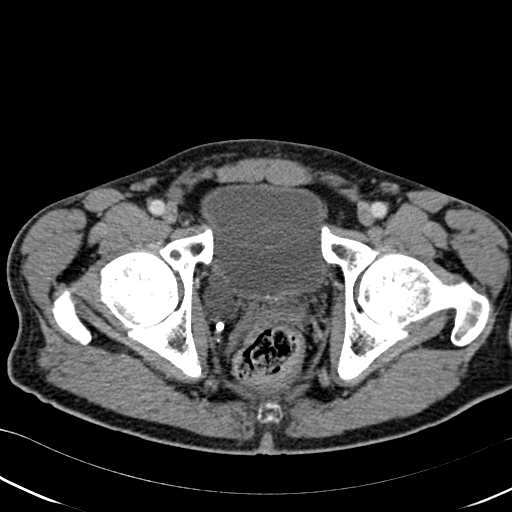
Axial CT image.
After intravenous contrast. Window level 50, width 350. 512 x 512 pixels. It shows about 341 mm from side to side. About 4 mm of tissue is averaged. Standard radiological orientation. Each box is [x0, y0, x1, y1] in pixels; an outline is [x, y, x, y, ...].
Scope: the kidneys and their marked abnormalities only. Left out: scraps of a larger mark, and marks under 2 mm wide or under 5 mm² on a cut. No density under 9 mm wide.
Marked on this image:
No kidney is on this slice, which lies roughly 18 cm below the level of the kidneys.